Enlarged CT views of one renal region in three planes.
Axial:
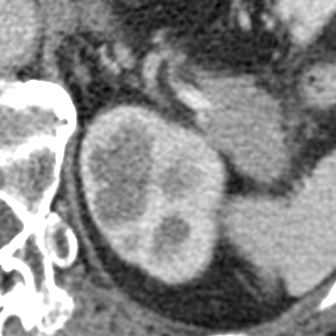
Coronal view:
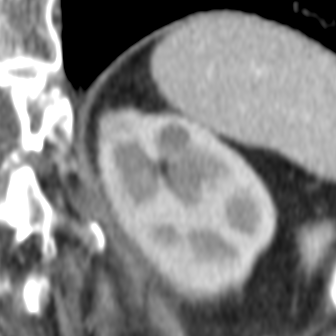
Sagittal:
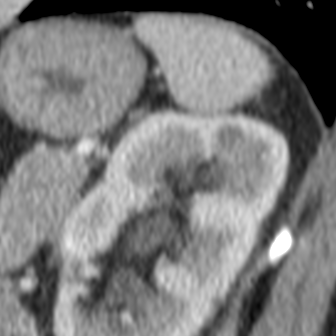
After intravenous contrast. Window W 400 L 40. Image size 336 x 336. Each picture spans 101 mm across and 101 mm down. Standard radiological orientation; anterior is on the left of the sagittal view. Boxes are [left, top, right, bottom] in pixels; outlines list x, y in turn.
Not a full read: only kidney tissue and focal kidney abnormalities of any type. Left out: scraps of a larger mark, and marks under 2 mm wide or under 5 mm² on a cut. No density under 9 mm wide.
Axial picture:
Left kidney tissue: [75, 106, 228, 284], cut through its upper pole.
| Finding | Site and notes | Size | Density | Location |
|---|---|---|---|---|
| focal lesion, left kidney | posterolateral part | 10 by 9 mm | - | [158, 214, 192, 247] |
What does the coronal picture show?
Left kidney tissue: [96, 107, 281, 297].
| Finding | Site and notes | Size | Density | Location |
|---|---|---|---|---|
| focal lesion, left kidney | upper pole | 9 by 6 mm | - | [160, 122, 192, 146] |
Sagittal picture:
The left renal parenchyma is at [49, 109, 293, 335] (cut off by the picture's edge).
| Finding | Site and notes | Size | Density | Location |
|---|---|---|---|---|
| focal lesion, left kidney | smaller than 5 mm in this plane | - | - | [209, 295, 224, 310] |
| focal lesion, left kidney | posterior upper pole | 8 by 6 mm | - | [214, 123, 245, 146] |
The focal lesion at [158, 214, 192, 247] (axial), [160, 122, 192, 146] (coronal) and [214, 123, 245, 146] (sagittal) is one and the same: left kidney, posterolateral upper pole, transverse 9 mm, AP 9 mm, craniocaudal 6 mm.